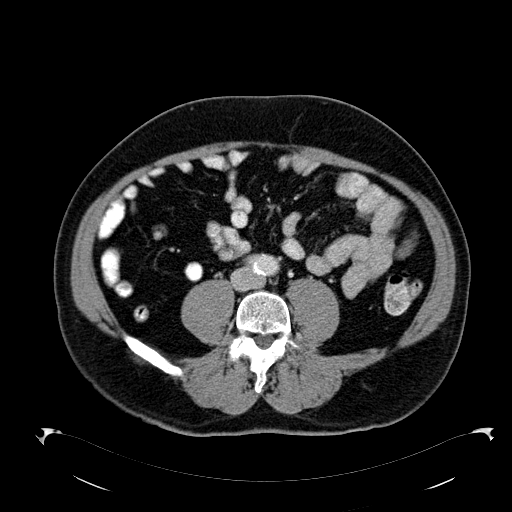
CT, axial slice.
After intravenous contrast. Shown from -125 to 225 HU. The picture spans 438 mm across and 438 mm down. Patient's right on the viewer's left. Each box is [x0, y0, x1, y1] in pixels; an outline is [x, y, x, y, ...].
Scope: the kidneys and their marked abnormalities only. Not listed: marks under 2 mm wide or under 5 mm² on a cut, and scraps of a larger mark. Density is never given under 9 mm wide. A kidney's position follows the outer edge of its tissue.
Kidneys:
The slice lies below the level of the kidneys, by less than 3 cm; no kidney tissue is cut.